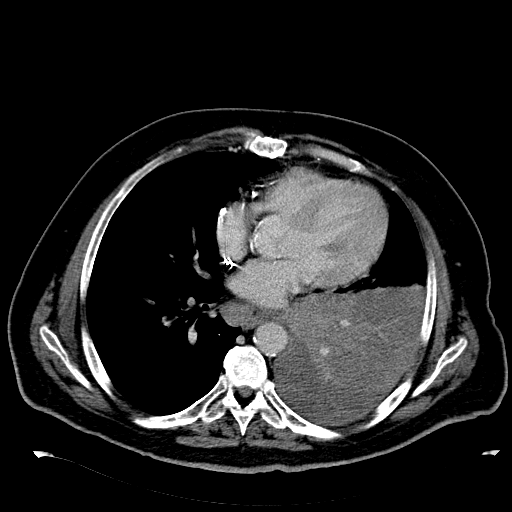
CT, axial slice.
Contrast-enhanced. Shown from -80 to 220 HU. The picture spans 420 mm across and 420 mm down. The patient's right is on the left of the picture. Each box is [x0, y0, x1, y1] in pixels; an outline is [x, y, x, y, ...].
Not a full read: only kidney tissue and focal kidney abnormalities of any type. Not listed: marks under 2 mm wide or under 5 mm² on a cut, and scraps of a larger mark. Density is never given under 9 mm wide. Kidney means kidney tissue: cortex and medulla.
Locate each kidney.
This slice is roughly 13 cm above the level of the kidneys and shows no kidney.
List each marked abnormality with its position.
None.